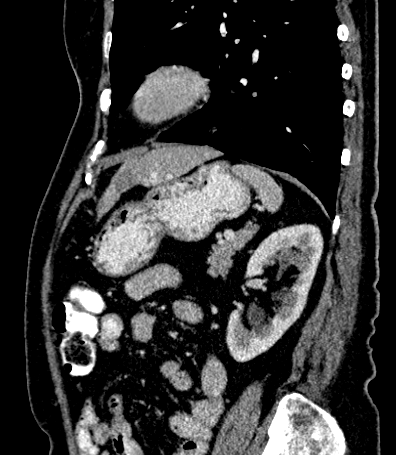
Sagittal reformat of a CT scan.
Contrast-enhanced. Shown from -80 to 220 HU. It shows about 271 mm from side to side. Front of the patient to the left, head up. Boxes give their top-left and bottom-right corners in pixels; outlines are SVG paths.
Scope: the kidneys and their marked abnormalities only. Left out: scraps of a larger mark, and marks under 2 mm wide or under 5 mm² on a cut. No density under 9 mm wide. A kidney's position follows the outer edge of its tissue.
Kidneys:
Left kidney tissue: x1=225 y1=222 x2=325 y2=363.
The left kidney shows no marked focal abnormality here.